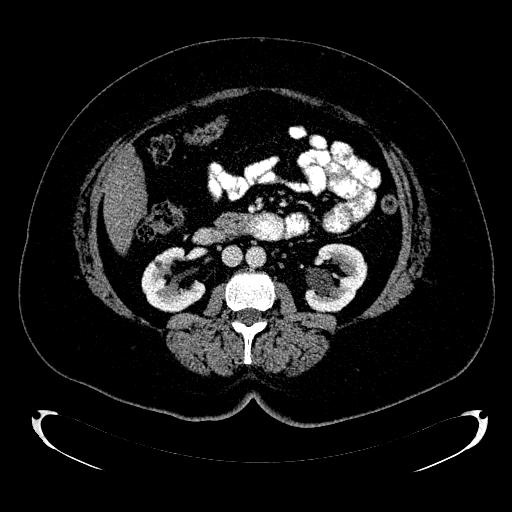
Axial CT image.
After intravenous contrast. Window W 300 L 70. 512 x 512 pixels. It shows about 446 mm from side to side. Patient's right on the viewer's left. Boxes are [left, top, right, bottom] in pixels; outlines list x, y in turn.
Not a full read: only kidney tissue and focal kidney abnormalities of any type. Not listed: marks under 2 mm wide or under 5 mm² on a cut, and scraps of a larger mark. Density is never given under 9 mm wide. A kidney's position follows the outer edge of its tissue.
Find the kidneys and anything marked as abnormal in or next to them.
Right kidney tissue: outline [172, 248, 183, 249, 184, 257, 175, 259, 169, 271, 164, 275, 163, 278, 165, 280, 165, 285, 177, 286, 180, 290, 190, 288, 196, 281, 204, 286, 204, 293, 199, 300, 193, 304, 190, 304, 184, 310, 170, 312, 157, 309, 149, 303, 146, 294, 143, 292, 142, 278, 150, 263, 153, 263, 159, 269, 163, 264, 163, 261, 158, 259, 157, 256], at the level of its mid portion. Left kidney tissue: outline [330, 244, 345, 244, 357, 249, 363, 255, 366, 264, 366, 277, 362, 286, 356, 291, 355, 297, 346, 307, 339, 311, 318, 311, 313, 309, 308, 303, 307, 299, 305, 298, 305, 294, 308, 290, 315, 289, 315, 292, 322, 296, 330, 294, 340, 285, 341, 280, 347, 276, 347, 274, 344, 272, 338, 263, 335, 263, 332, 259, 323, 259, 319, 257, 320, 248], cut through its mid portion.
[{"finding": "focal lesion", "kidney": "right", "site": "anterior part", "size": "10 x 8 mm", "location": "[152, 257, 164, 270]"},
{"finding": "area marked in the renal sinus", "kidney": "left", "density": "attenuation near 10 HU, close to water in density, darker than the nearby kidney tissue (about 75 HU)", "notes": "possibly part of the collecting system rather than a lesion", "location": "[306, 267, 333, 294]"}]